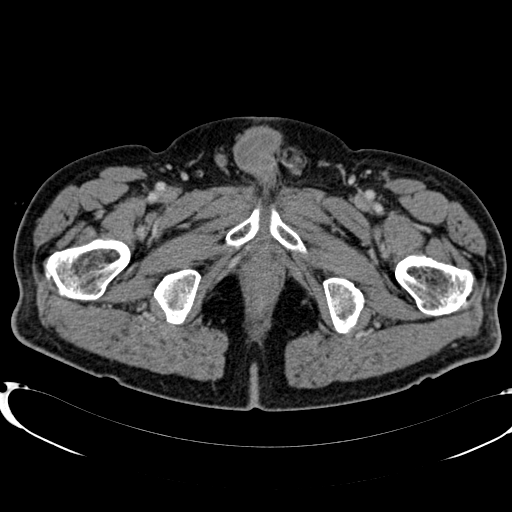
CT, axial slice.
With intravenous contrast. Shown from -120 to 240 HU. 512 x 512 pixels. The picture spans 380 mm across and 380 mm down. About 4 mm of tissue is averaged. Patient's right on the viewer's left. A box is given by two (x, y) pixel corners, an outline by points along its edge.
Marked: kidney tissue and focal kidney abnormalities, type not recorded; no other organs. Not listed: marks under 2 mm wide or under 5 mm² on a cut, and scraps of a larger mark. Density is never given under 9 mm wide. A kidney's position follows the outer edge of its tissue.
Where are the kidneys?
This slice is roughly 19 cm below the level of the kidney and shows no kidney.
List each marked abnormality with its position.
None.